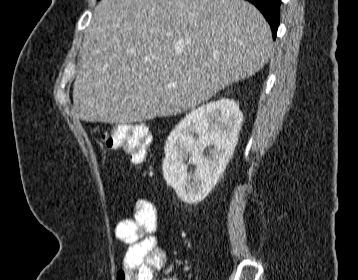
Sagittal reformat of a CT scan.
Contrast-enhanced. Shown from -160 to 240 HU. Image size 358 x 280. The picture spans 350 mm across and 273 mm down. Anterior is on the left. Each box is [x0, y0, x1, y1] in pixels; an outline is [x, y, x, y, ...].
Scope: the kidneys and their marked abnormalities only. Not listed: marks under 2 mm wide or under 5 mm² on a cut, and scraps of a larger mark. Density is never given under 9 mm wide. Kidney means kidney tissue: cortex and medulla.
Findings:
Right kidney [161, 98, 245, 205].
No lesion is recorded in the right kidney on this cut.